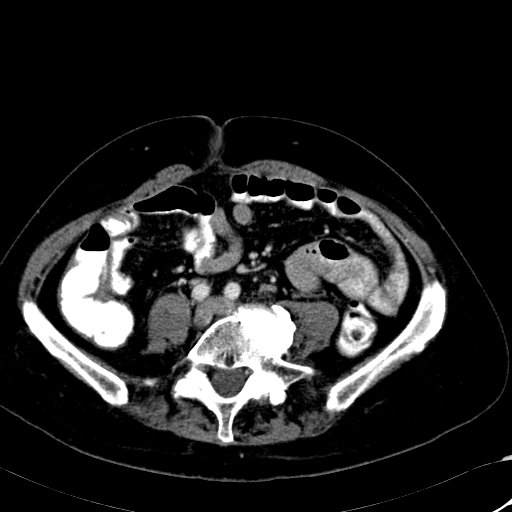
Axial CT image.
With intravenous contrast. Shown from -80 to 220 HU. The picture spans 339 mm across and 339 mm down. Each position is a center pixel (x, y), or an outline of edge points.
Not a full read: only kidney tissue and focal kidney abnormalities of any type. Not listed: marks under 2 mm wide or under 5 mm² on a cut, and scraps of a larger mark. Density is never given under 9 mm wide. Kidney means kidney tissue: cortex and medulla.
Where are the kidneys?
No kidney is on this slice, which lies roughly 4 cm below the level of the kidney.
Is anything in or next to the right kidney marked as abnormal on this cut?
No.
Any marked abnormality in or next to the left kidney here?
No.